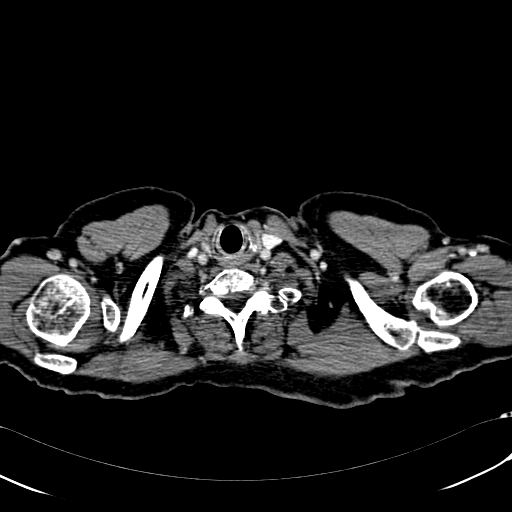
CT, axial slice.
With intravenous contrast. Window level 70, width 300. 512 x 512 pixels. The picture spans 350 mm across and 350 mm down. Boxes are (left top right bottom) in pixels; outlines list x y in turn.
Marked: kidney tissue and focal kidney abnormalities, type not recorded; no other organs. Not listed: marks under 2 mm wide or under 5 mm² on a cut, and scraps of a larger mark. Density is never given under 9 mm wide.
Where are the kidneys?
No kidney is on this slice, which lies roughly 28 cm above the level of the kidneys.
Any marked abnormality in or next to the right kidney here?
No.
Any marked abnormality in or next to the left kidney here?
No.